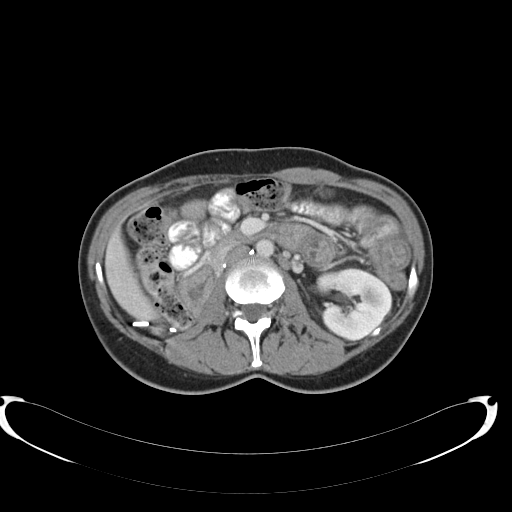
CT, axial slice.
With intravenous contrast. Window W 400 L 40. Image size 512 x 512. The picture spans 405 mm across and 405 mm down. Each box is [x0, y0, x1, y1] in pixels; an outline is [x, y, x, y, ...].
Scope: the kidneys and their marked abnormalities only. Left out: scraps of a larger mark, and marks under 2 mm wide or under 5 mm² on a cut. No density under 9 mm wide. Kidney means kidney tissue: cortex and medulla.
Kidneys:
There is no right kidney. The left renal parenchyma is at [317, 268, 393, 342], cut through its interpolar region.